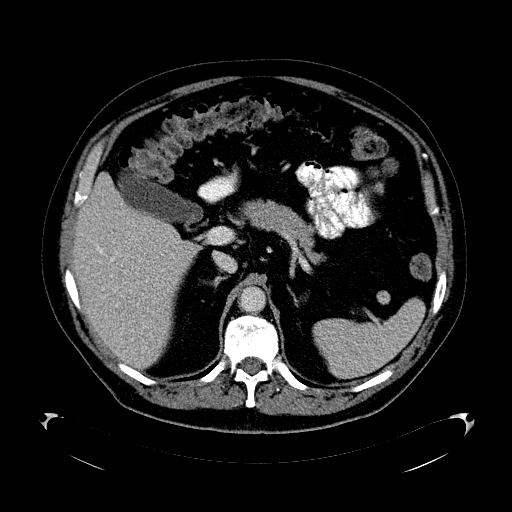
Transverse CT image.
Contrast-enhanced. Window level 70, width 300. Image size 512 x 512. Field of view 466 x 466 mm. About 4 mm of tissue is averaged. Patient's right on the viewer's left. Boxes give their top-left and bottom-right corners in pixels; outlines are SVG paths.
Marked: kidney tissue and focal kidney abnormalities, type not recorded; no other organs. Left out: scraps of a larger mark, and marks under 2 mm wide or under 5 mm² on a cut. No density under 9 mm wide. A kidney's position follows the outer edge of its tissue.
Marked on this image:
The slice lies above the level of the kidneys, by less than 3 cm; no kidney tissue is cut.